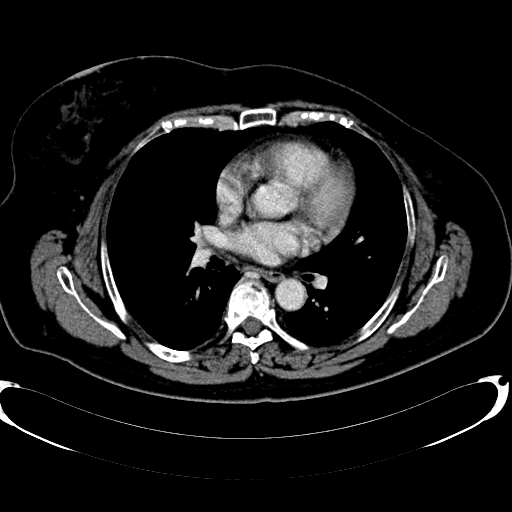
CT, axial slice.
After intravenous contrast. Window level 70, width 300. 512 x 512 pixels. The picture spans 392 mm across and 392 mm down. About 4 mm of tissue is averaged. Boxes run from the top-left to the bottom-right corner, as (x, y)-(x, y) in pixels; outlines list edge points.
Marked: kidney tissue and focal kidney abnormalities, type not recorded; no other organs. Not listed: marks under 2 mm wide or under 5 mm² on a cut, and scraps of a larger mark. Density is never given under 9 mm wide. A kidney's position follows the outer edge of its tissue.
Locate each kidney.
No kidney is on this slice, which lies roughly 12 cm above the level of the kidneys.
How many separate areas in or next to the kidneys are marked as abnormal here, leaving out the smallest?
None.